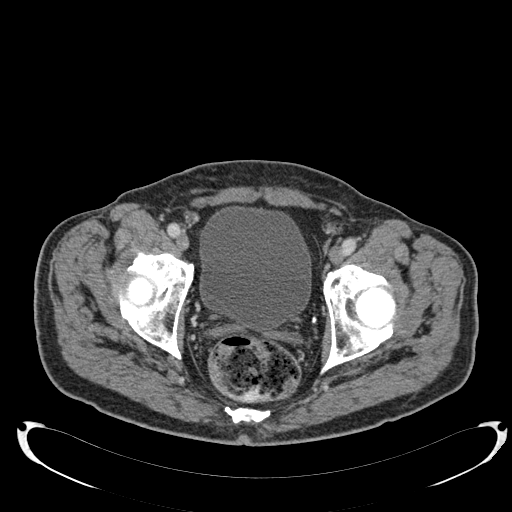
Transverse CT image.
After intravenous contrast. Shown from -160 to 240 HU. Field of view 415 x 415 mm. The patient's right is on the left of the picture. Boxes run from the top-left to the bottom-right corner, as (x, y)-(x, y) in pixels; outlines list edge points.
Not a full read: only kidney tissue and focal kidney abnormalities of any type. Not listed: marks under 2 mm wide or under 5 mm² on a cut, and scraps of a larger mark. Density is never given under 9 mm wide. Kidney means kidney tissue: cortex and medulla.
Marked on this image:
This slice is about 15 cm below the level of the kidneys and shows no kidney.